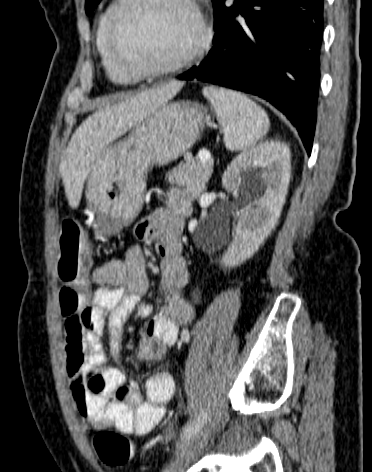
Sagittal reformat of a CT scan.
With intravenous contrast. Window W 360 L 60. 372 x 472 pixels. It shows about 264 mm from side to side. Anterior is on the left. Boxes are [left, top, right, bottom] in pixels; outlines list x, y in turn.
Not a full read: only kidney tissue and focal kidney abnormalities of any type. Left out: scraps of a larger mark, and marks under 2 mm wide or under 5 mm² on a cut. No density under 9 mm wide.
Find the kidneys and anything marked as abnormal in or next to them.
Left kidney [219, 138, 293, 269].
The left kidney shows no marked lesion here.